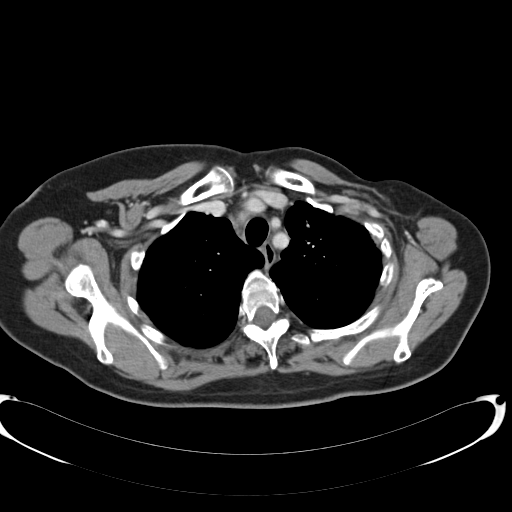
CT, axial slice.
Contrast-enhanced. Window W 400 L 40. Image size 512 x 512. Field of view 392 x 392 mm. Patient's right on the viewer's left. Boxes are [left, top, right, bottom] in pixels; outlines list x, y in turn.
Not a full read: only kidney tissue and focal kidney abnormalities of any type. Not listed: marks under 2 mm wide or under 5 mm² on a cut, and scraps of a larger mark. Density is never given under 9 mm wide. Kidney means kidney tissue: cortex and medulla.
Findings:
No kidney is on this slice, which lies roughly 22 cm above the level of the kidneys.